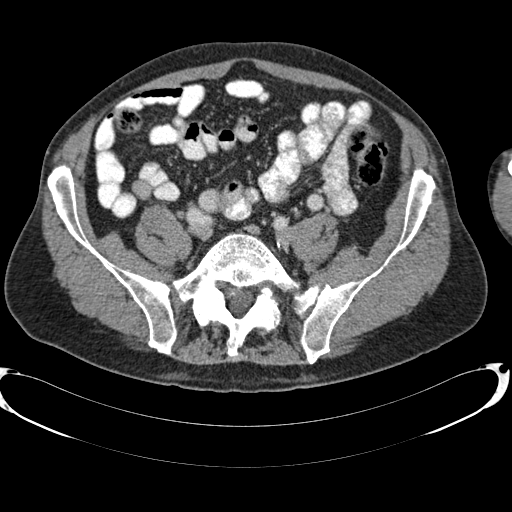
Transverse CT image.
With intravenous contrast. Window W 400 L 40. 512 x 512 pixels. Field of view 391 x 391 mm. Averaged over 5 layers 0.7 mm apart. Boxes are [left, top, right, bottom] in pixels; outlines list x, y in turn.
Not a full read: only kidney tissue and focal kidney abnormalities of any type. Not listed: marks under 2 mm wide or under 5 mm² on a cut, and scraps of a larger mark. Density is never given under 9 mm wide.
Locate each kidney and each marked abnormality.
This slice is about 5 cm below the level of the kidneys and shows no kidney.